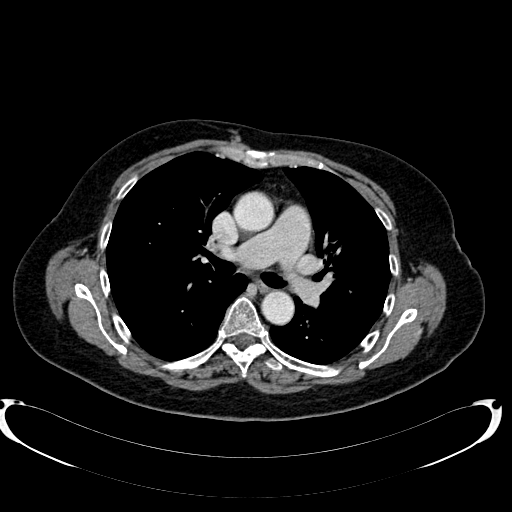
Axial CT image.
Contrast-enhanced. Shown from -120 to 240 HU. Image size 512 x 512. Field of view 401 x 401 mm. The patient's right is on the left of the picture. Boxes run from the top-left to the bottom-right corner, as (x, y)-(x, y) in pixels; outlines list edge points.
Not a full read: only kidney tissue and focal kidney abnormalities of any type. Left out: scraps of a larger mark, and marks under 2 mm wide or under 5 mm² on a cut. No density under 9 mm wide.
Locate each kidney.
The slice lies above the level of the kidneys, by roughly 14 cm; no kidney tissue is cut.
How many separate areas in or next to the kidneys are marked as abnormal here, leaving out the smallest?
None.